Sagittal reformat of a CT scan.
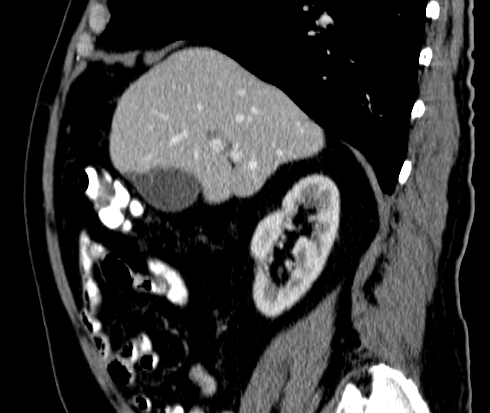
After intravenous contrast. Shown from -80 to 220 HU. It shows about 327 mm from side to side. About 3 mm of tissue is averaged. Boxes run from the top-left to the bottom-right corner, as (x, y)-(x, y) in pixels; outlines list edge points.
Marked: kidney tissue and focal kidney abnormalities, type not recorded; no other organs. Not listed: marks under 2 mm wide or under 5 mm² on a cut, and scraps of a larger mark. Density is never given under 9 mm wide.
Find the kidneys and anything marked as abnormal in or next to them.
The right renal parenchyma is at (250, 172)-(342, 320).
No lesion is recorded in the right kidney on this cut.